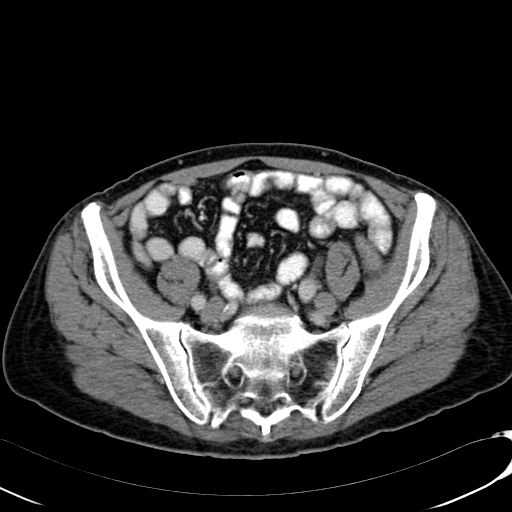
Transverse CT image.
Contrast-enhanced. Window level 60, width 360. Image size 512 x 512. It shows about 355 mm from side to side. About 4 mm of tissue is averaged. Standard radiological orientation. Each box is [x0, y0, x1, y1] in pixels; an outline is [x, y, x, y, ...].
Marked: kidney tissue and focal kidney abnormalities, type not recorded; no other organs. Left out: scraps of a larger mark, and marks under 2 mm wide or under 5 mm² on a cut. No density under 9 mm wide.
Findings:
The slice lies below the level of the kidneys, by about 8 cm; no kidney tissue is cut.